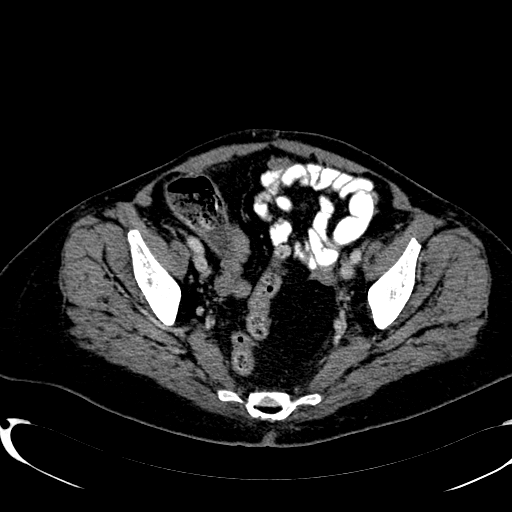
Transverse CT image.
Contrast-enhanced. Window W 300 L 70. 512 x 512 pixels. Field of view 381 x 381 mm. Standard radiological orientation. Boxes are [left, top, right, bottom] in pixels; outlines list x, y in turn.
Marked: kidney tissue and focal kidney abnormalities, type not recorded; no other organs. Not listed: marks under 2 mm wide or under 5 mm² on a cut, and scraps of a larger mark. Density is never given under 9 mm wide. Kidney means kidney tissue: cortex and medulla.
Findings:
This slice is roughly 10 cm below the level of the kidneys and shows no kidney.